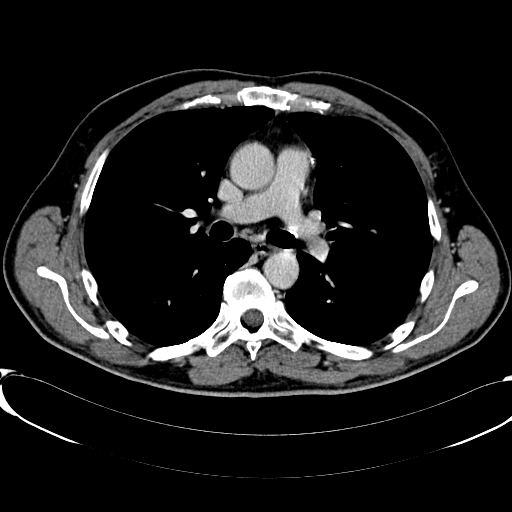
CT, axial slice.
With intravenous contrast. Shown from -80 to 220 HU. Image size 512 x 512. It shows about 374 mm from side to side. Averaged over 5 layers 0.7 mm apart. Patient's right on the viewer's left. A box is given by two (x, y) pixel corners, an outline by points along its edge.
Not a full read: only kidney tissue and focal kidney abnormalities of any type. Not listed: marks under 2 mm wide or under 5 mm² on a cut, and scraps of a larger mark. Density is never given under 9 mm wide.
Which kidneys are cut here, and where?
No kidney is on this slice, which lies about 14 cm above the level of the kidneys.
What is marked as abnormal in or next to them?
None.